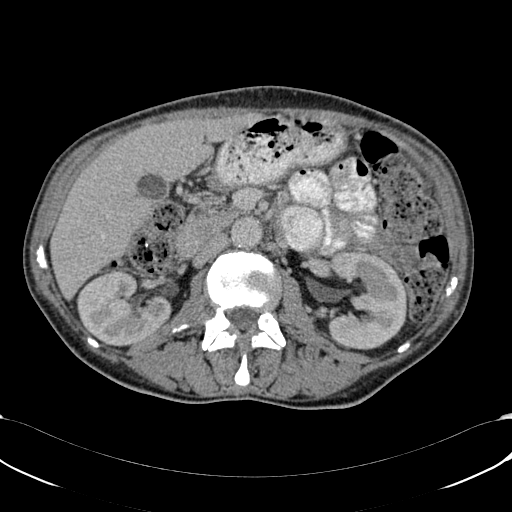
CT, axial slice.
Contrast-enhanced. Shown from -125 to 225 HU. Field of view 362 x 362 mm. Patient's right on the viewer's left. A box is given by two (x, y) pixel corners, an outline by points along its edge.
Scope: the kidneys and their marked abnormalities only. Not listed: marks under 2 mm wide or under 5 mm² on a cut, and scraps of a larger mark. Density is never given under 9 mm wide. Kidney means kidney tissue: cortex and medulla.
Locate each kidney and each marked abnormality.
Right kidney tissue: (76, 270)-(173, 347). Left kidney (327, 251)-(409, 351); the slice crosses its interpolar region.
No focal abnormality is marked in either kidney on this image.